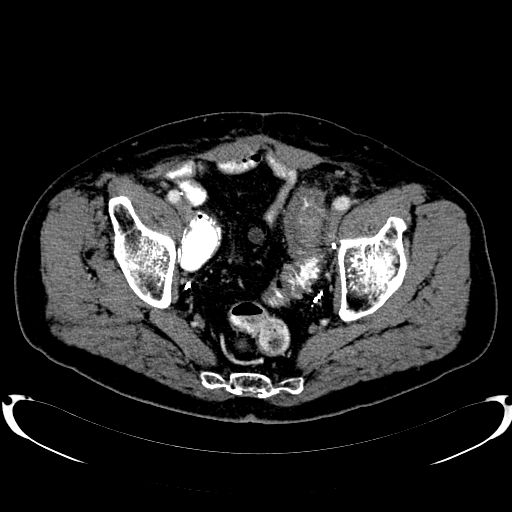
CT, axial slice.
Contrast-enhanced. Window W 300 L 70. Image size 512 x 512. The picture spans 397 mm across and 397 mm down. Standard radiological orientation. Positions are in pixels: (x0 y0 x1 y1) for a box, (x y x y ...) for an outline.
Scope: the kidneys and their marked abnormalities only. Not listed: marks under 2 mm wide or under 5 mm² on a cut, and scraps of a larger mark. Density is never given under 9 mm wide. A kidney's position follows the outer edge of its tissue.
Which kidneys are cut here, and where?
This slice is roughly 13 cm below the level of the kidneys and shows no kidney.
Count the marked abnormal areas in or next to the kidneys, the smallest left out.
None.